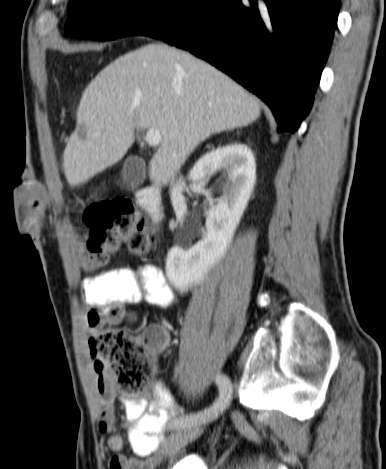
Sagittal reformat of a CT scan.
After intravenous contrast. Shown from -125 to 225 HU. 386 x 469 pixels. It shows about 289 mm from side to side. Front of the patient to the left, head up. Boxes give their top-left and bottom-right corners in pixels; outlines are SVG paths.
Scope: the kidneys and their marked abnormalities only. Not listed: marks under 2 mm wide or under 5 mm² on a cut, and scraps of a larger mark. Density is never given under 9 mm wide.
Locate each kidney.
Right kidney tissue: x1=164 y1=142 x2=258 y2=294.
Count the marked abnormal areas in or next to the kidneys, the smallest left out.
None to list on this cut.